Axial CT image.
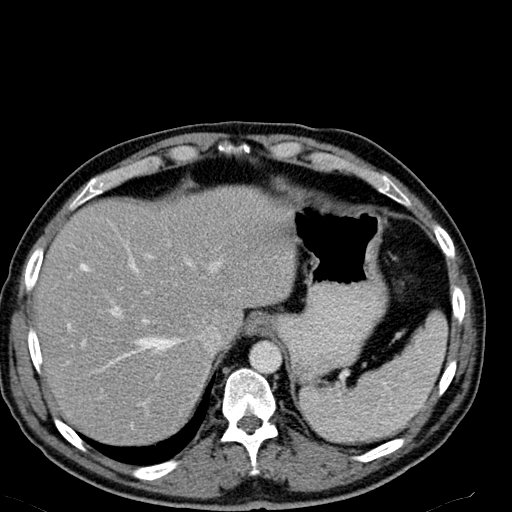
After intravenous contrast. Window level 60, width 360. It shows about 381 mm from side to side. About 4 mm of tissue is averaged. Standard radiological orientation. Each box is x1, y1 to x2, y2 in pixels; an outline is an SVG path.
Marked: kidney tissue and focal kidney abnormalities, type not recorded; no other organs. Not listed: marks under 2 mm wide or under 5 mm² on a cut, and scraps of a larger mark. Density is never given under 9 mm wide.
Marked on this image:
This slice is about 4 cm above the level of the kidneys and shows no kidney.